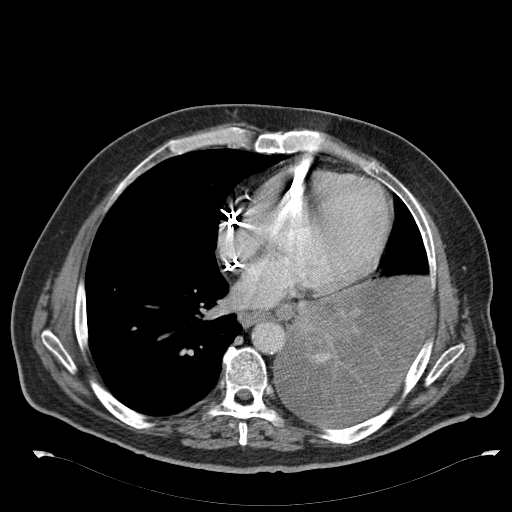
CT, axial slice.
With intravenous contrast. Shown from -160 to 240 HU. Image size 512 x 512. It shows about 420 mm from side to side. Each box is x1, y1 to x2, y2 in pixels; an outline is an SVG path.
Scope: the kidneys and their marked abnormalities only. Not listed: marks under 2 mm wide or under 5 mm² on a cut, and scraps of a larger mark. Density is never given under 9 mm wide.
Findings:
This slice is roughly 12 cm above the level of the kidneys and shows no kidney.